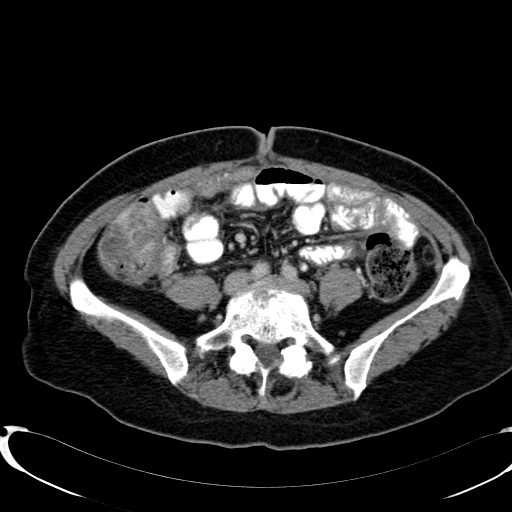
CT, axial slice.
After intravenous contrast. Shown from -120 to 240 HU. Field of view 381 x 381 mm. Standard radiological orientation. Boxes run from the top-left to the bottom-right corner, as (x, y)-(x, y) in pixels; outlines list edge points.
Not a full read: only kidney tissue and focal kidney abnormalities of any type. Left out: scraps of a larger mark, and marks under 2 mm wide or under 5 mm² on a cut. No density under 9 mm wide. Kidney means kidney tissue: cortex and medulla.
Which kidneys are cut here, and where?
The slice lies below the level of the kidneys, by roughly 3 cm; no kidney tissue is cut.
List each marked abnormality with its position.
None.